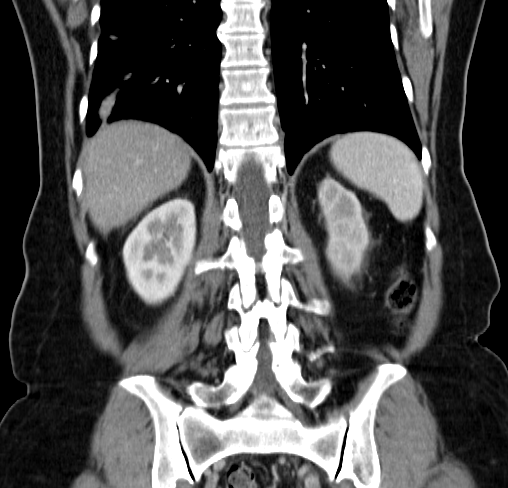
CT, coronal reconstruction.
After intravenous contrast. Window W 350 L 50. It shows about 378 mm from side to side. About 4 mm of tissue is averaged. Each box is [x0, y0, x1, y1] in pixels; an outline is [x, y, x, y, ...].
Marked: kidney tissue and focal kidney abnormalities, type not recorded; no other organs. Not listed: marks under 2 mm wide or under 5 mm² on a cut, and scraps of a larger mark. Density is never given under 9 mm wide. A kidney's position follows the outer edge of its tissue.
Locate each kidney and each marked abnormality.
Right kidney [121, 196, 197, 305]. Left kidney tissue: [316, 175, 372, 281].
No focal abnormality is recorded in either kidney on this cut.